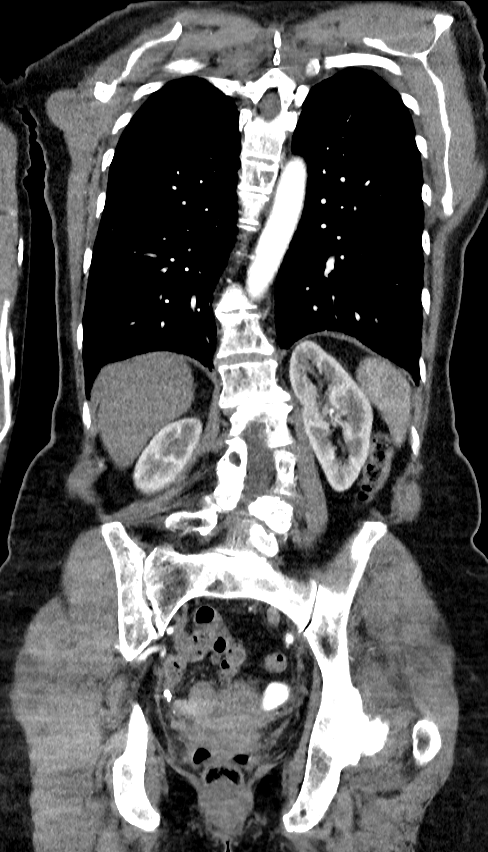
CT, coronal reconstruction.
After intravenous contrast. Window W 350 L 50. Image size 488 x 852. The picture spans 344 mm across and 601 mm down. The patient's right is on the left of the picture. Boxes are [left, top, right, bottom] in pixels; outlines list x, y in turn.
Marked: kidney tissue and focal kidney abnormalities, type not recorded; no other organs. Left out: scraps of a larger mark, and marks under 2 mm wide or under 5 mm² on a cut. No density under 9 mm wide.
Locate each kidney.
Right kidney [132, 417, 204, 494]. The left renal parenchyma is at [288, 339, 375, 493].
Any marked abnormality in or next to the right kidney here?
No. No focal abnormality is marked in the right kidney on this image.
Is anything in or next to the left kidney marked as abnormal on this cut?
No. No focal abnormality is recorded in the left kidney on this cut.